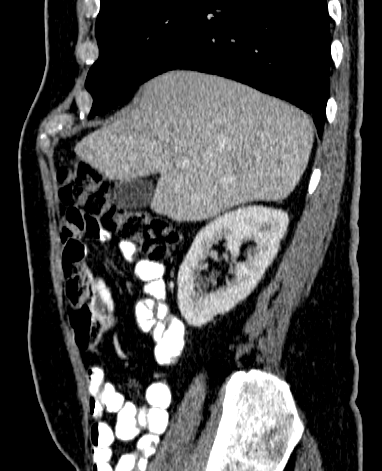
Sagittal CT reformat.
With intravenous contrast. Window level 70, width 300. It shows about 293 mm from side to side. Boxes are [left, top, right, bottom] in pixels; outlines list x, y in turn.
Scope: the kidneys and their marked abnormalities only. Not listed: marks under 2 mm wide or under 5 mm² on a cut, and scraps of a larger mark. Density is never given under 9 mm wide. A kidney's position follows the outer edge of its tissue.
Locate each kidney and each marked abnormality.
Right kidney tissue: outline [249, 205, 262, 205, 270, 209, 281, 209, 289, 217, 287, 229, 283, 234, 281, 242, 278, 245, 277, 255, 274, 257, 270, 266, 266, 269, 259, 283, 256, 285, 255, 289, 246, 299, 241, 301, 224, 315, 217, 315, 204, 326, 201, 326, 199, 328, 195, 326, 190, 326, 180, 312, 179, 304, 177, 302, 177, 281, 180, 264, 186, 257, 187, 252, 190, 249, 197, 233, 209, 221, 212, 221, 216, 217, 219, 217, 223, 213, 229, 213, 235, 209, 242, 209].
No focal abnormality is marked in the right kidney on this image.